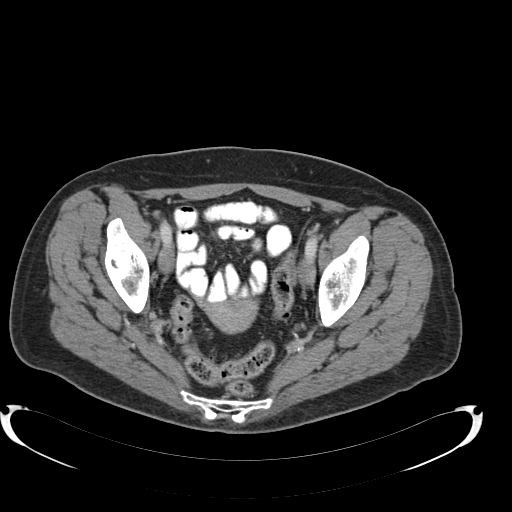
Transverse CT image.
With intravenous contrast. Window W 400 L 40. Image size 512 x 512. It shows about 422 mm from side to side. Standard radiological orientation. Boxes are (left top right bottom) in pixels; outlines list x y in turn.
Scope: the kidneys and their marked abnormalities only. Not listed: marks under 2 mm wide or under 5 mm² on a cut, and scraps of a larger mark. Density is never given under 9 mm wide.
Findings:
This slice is roughly 14 cm below the level of the kidneys and shows no kidney.